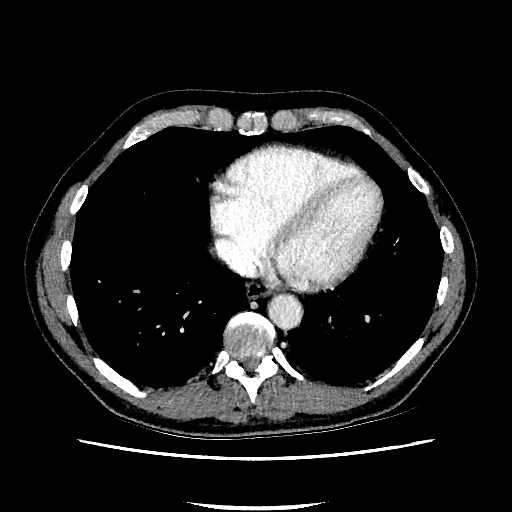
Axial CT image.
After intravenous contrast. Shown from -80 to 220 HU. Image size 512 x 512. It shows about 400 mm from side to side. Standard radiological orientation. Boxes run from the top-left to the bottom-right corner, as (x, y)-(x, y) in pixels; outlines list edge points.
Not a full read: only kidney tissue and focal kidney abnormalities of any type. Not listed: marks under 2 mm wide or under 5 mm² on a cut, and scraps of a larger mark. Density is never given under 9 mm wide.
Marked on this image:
No kidney is on this slice, which lies roughly 7 cm above the level of the kidneys.